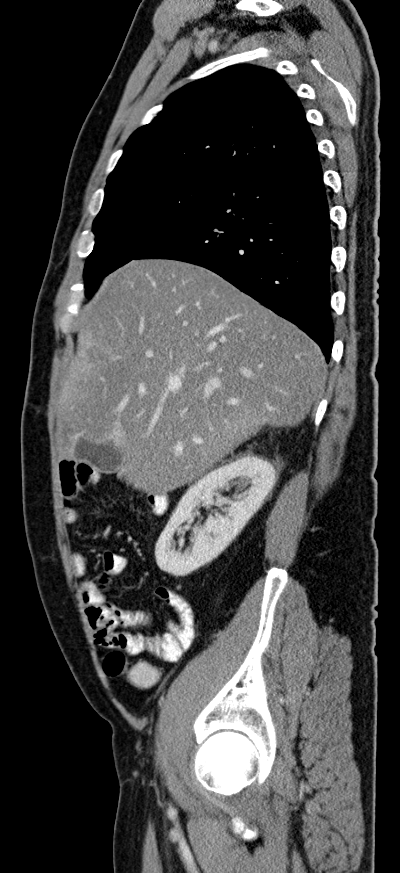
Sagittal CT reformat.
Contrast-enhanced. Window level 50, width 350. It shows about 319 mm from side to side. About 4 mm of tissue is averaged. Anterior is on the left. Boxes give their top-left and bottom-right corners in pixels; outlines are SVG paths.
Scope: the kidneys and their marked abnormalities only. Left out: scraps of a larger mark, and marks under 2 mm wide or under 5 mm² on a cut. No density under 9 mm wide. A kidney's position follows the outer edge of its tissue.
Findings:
The right renal parenchyma is at x1=153 y1=453 x2=277 y2=579.
No focal abnormality is recorded in the right kidney on this cut.